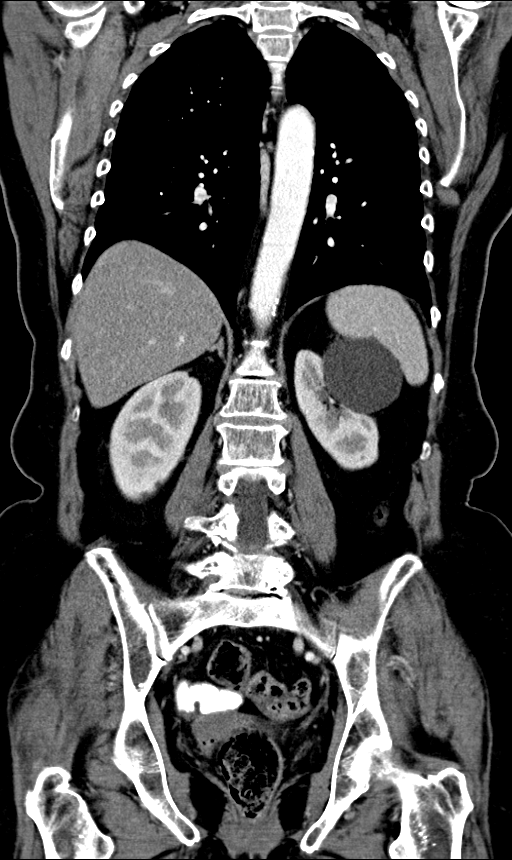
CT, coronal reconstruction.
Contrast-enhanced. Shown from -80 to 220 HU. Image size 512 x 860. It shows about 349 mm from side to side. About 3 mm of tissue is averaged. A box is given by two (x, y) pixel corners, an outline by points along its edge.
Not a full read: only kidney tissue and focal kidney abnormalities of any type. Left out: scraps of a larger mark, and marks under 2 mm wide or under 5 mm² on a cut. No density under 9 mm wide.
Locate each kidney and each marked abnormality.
The right renal parenchyma is at (108, 367)-(203, 502). Left kidney tissue: outline (301, 350) (310, 351) (319, 357) (324, 357) (324, 382) (326, 387) (335, 397) (335, 400) (331, 400) (327, 396) (326, 397) (326, 403) (330, 409) (338, 409) (341, 405) (344, 405) (356, 413) (368, 414) (374, 419) (378, 429) (378, 456) (376, 461) (372, 465) (365, 468) (353, 470) (343, 468) (333, 459) (332, 456) (320, 444) (312, 433) (304, 415) (299, 408) (294, 385) (294, 368) (296, 357).
Focal abnormality of the left kidney, lateral part, 5.7 x 5.0 cm, outline (342, 337) (350, 337) (354, 339) (365, 337) (375, 338) (390, 352) (400, 366) (402, 375) (400, 391) (395, 399) (386, 407) (369, 414) (357, 414) (339, 403) (325, 387) (323, 380) (323, 363) (325, 352) (333, 342); mean about 10 HU, close to water in density.
The right kidney shows no marked focal abnormality here.